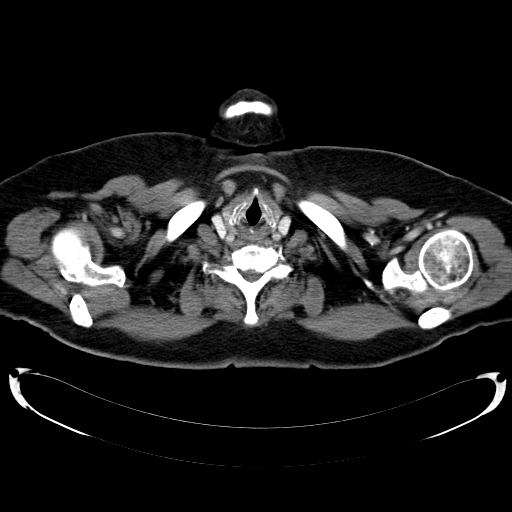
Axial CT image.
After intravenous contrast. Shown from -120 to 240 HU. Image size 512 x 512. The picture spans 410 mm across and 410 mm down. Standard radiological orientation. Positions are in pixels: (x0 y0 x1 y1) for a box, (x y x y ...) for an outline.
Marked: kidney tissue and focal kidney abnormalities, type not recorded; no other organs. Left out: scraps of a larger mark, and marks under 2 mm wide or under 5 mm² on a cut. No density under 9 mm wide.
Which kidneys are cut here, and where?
No kidney is on this slice, which lies about 33 cm above the level of the kidney.
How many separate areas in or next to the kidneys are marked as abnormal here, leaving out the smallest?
None.